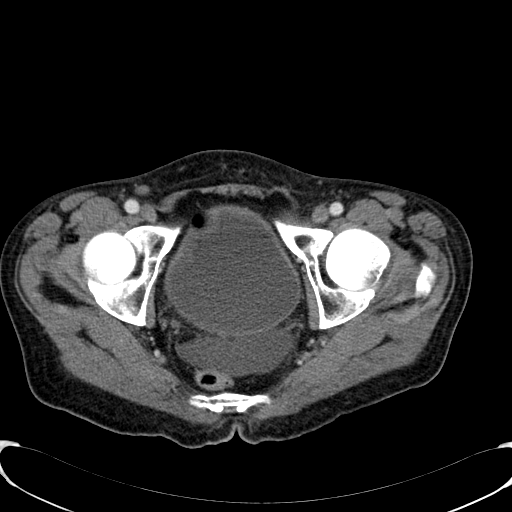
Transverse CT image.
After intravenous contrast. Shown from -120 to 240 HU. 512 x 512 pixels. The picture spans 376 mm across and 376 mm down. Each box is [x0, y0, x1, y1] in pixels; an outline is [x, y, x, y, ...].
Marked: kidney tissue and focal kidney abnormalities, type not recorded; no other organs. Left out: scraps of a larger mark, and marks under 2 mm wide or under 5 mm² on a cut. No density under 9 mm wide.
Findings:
The slice lies below the level of the kidneys, by about 15 cm; no kidney tissue is cut.